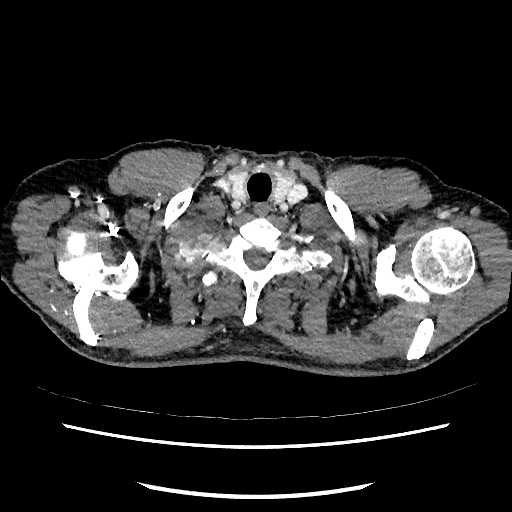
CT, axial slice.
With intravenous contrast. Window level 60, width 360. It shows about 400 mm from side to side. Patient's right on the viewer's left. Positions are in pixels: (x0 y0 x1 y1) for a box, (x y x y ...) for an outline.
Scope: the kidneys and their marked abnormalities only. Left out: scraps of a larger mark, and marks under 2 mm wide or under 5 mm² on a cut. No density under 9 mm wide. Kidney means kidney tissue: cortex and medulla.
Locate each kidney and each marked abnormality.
No kidney is on this slice, which lies about 25 cm above the level of the kidneys.